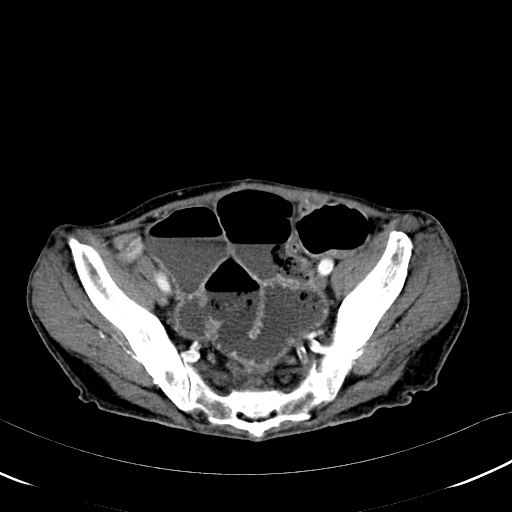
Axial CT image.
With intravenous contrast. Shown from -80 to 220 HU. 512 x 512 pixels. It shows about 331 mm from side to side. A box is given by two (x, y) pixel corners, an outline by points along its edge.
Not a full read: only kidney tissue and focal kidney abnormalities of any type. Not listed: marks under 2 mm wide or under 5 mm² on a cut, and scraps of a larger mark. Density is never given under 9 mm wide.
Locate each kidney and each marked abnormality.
This slice is about 14 cm below the level of the kidneys and shows no kidney.